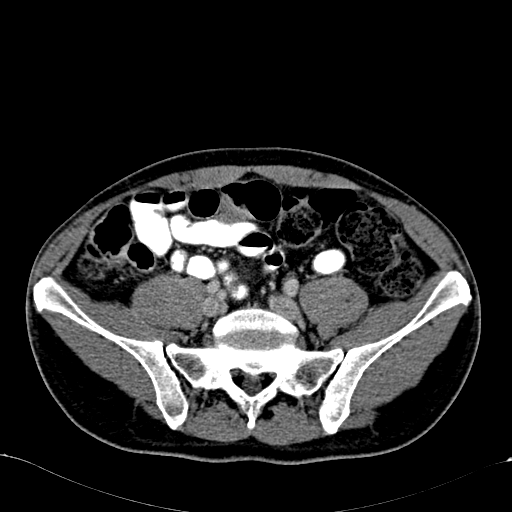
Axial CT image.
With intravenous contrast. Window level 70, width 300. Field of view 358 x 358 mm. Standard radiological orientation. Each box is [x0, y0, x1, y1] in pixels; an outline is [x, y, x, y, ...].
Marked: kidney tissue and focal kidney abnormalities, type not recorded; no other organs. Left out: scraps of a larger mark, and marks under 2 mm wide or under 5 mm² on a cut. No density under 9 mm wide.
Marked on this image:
No kidney is on this slice, which lies roughly 6 cm below the level of the kidney.